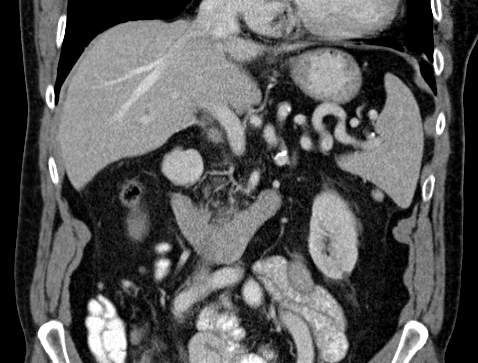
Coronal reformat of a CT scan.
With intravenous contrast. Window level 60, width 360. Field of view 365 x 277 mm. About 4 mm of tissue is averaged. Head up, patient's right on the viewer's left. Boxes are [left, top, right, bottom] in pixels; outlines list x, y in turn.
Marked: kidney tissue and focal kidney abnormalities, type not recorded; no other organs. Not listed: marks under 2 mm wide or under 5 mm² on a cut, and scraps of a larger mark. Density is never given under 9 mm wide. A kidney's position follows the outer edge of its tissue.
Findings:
The right renal parenchyma is at [128, 210, 145, 238]. Left kidney [307, 190, 360, 282].
| Finding | Site and notes | Size | Density | Location |
|---|---|---|---|---|
| focal lesion, left kidney | lateral lower pole | 6 x 5 mm | - | [341, 271, 351, 280] |
No focal abnormality is marked in the right kidney on this image.